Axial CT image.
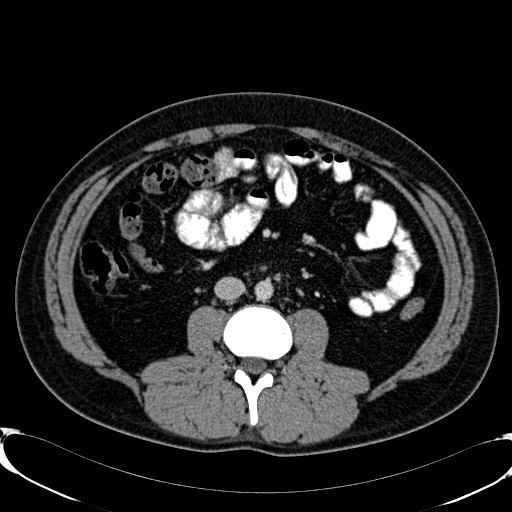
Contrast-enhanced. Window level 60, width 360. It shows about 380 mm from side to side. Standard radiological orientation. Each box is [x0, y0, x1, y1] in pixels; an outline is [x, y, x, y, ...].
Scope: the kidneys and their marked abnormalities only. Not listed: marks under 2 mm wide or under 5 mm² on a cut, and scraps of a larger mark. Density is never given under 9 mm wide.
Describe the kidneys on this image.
No kidney is on this slice, which lies less than 3 cm below the level of the kidneys.